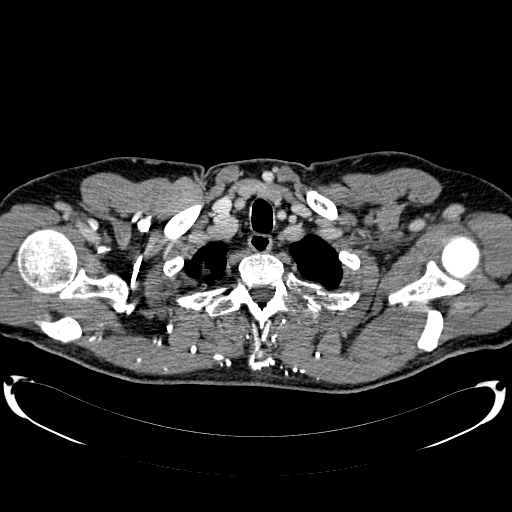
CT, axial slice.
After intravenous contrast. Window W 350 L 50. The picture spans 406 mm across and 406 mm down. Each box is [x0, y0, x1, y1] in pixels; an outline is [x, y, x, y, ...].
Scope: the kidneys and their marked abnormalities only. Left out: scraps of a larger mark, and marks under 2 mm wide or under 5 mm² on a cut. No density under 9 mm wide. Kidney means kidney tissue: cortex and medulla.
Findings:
No kidney is on this slice, which lies roughly 29 cm above the level of the kidneys.